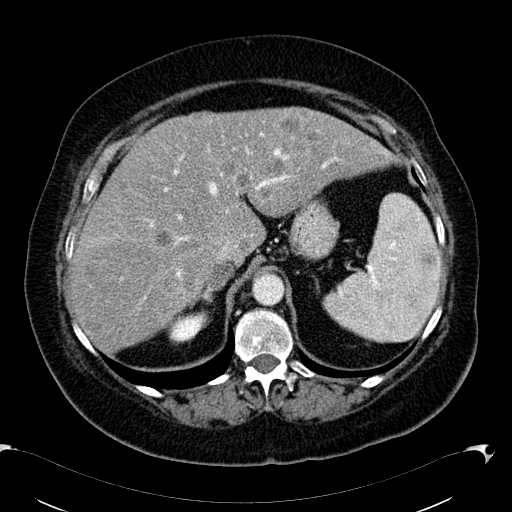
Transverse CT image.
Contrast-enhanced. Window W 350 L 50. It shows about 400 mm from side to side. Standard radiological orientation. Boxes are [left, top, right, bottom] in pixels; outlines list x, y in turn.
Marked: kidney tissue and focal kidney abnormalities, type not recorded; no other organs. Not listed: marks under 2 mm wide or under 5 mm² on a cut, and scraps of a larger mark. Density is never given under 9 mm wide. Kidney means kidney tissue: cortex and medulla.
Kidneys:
The right renal parenchyma is at [171, 314, 206, 343], cut through its upper third. The left kidney is not seen on this cut.
The right kidney shows no marked abnormality here.